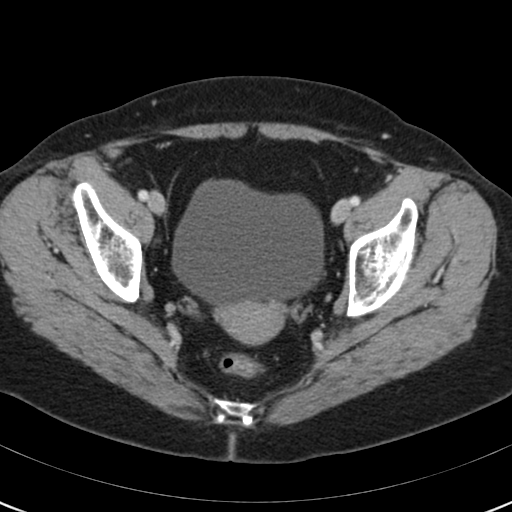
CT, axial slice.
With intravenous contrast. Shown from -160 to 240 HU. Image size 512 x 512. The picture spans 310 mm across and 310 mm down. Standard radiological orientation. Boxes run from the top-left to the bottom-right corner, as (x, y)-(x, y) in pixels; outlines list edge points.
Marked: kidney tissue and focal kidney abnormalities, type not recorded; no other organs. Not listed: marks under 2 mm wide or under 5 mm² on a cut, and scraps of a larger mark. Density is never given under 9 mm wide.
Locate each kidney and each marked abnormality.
No kidney is on this slice, which lies roughly 17 cm below the level of the kidneys.